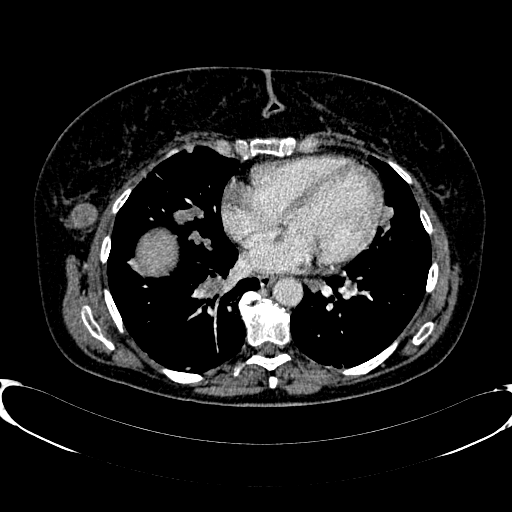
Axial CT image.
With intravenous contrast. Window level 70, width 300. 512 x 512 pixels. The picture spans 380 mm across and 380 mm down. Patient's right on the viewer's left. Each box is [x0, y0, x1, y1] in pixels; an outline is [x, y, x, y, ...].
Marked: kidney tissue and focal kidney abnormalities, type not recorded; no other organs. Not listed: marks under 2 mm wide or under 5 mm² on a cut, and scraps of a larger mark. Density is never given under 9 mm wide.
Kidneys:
This slice is roughly 7 cm above the level of the kidneys and shows no kidney.